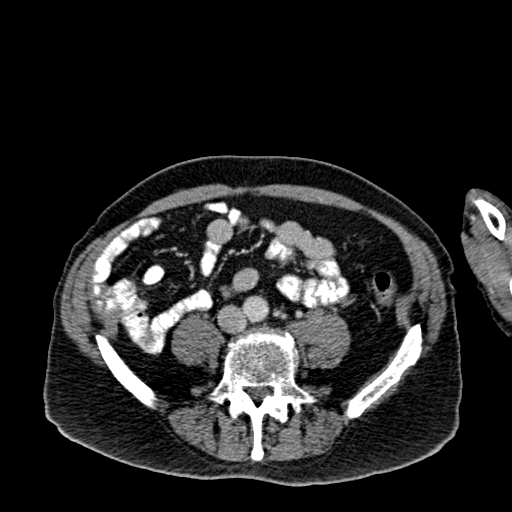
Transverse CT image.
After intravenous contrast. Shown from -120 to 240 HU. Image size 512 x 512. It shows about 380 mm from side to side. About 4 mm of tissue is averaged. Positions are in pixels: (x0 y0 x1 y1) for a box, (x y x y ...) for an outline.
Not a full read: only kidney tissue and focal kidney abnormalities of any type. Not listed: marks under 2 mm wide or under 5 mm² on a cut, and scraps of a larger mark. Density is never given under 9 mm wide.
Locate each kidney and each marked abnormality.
The slice lies below the level of the kidney, by less than 3 cm; no kidney tissue is cut.